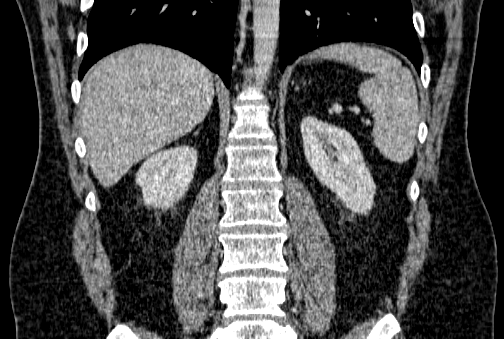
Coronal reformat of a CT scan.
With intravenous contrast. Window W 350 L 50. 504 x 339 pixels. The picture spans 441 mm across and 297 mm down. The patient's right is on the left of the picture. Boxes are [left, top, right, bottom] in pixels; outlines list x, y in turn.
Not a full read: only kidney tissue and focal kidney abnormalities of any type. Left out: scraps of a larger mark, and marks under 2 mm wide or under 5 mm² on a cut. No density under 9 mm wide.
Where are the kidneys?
The right renal parenchyma is at [134, 144, 199, 209]. Left kidney tissue: [299, 113, 377, 215].
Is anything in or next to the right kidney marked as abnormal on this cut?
No. The right kidney shows no marked lesion here.
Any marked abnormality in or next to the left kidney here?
No. No lesion is recorded in the left kidney on this cut.